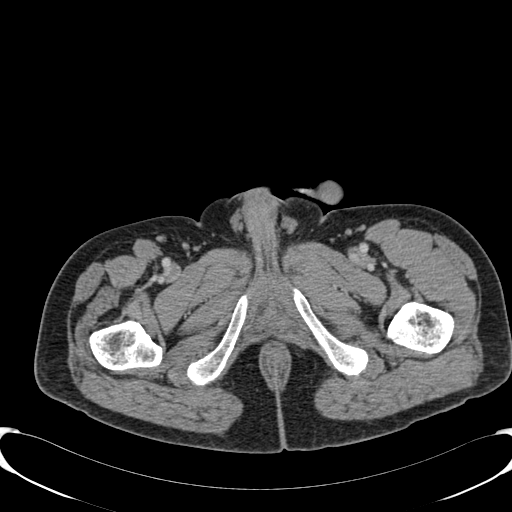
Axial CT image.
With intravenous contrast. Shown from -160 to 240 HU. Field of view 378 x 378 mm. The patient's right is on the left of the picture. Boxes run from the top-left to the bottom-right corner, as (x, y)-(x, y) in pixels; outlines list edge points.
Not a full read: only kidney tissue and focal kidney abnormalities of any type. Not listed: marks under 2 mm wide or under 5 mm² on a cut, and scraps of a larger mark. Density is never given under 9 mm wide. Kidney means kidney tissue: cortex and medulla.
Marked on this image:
This slice is roughly 20 cm below the level of the kidney and shows no kidney.